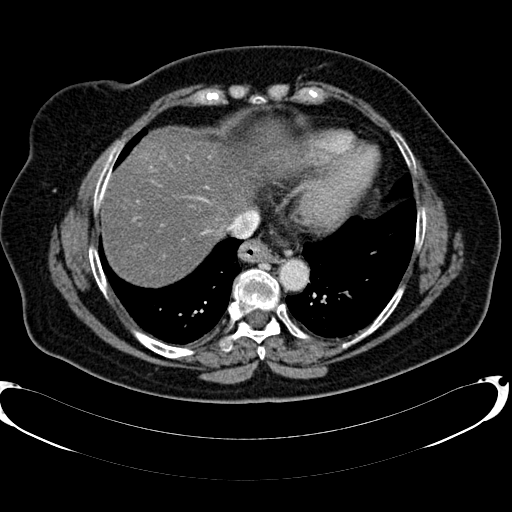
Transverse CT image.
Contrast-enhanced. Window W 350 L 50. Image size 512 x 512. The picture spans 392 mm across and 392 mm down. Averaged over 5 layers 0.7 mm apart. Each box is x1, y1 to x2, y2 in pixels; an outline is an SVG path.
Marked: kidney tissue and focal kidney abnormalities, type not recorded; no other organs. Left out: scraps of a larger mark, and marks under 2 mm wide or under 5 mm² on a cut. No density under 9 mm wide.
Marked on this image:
The slice lies above the level of the kidneys, by roughly 7 cm; no kidney tissue is cut.